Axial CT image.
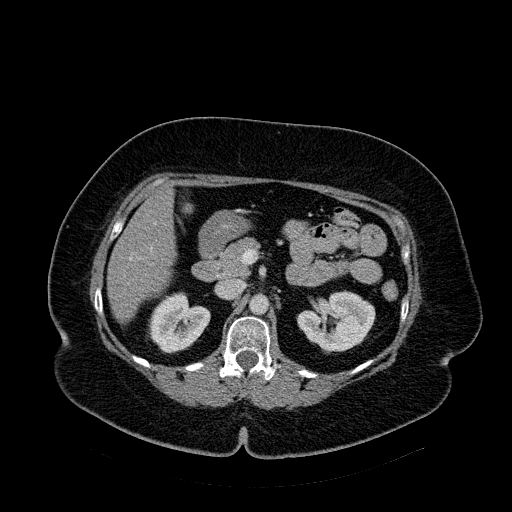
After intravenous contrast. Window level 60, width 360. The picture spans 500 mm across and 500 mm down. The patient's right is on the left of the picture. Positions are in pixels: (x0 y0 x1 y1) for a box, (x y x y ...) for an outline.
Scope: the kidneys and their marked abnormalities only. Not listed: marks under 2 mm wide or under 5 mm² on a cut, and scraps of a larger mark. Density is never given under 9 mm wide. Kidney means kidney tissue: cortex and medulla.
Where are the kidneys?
The right renal parenchyma is at (150 292 212 355). The left renal parenchyma is at (296 290 377 353).
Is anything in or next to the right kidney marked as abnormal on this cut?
No. No focal abnormality is marked in the right kidney on this image.
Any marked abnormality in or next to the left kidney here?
No. No focal abnormality is marked in the left kidney on this image.